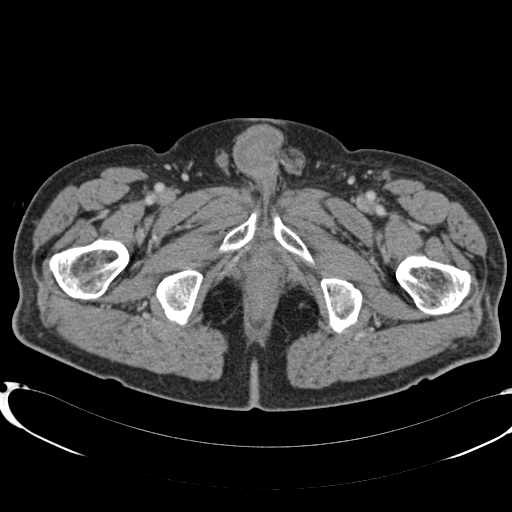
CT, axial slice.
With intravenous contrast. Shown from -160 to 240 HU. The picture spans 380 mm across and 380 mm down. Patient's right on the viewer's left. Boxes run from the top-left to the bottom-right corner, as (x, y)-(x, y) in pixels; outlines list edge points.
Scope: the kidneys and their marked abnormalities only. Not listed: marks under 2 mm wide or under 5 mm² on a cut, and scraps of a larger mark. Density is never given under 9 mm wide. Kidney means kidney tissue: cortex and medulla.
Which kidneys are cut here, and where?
The slice lies below the level of the kidney, by roughly 19 cm; no kidney tissue is cut.
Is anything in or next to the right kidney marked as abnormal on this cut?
No.
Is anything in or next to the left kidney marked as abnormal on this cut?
No.